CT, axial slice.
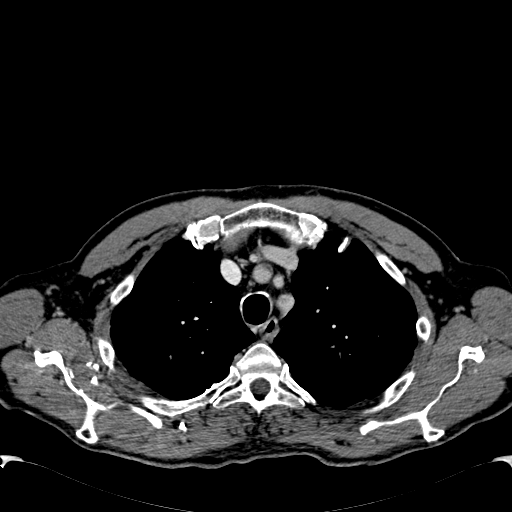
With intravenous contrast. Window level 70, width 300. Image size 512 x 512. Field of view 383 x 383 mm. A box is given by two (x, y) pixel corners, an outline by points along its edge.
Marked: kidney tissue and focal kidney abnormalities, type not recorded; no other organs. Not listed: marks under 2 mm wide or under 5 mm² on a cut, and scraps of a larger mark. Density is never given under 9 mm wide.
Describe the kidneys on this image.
No kidney is on this slice, which lies roughly 21 cm above the level of the kidneys.